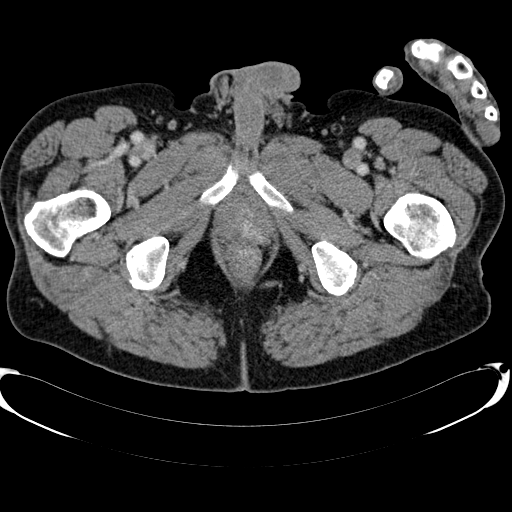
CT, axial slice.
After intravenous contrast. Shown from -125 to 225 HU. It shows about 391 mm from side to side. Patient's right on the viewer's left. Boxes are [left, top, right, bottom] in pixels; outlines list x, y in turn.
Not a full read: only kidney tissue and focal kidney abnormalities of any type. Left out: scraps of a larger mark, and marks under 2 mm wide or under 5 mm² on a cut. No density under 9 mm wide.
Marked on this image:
This slice is roughly 21 cm below the level of the kidneys and shows no kidney.